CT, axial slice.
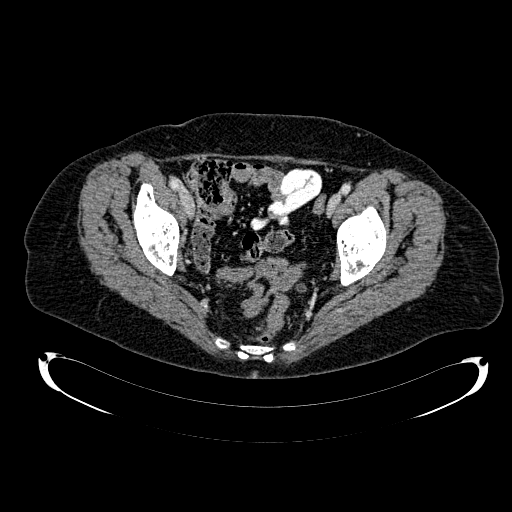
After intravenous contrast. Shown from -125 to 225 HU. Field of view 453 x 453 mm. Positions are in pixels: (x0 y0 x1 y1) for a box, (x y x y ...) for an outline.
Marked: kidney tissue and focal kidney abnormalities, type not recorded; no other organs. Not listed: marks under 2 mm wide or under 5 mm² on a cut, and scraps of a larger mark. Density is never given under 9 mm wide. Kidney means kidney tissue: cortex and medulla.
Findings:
The slice lies below the level of the kidneys, by about 12 cm; no kidney tissue is cut.